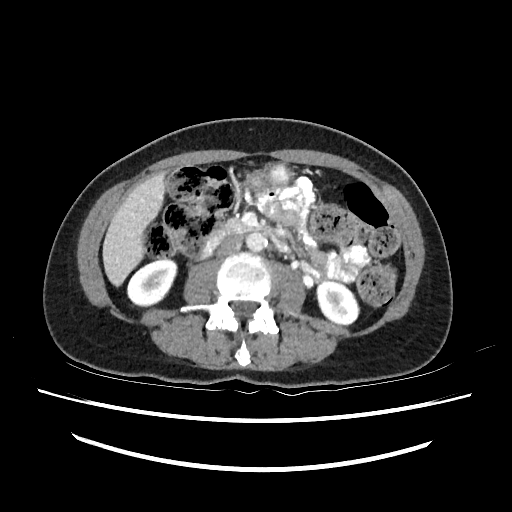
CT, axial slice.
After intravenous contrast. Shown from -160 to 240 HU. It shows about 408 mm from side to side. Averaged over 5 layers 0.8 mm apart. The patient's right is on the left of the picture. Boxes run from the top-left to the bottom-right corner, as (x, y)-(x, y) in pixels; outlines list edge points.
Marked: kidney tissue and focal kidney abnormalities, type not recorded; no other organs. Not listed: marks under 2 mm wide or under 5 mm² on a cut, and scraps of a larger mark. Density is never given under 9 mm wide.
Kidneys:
Right kidney tissue: outline (163, 260) (171, 260) (178, 267) (175, 279) (166, 296) (150, 307) (140, 307) (135, 305) (128, 298) (129, 281) (139, 270) (144, 268) (148, 264), cut through its lower third. Left kidney tissue: outline (323, 282) (336, 282) (351, 291) (359, 309) (358, 317) (353, 323) (336, 324) (325, 317) (318, 298) (318, 287), cut through its lower third.
No abnormality is recorded in either kidney on this cut.